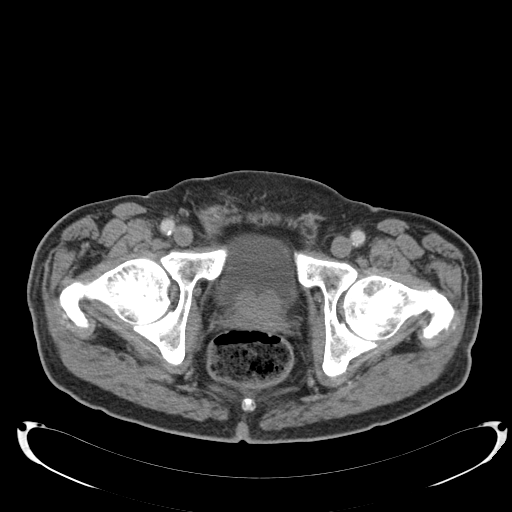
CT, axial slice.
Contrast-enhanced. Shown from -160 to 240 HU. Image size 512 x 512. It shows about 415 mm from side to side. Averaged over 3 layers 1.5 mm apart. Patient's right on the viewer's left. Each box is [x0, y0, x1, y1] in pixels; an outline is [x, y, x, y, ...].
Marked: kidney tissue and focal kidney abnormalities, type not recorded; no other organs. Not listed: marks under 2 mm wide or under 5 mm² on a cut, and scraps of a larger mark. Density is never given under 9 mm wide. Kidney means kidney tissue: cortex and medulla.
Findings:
The slice lies below the level of the kidneys, by about 17 cm; no kidney tissue is cut.